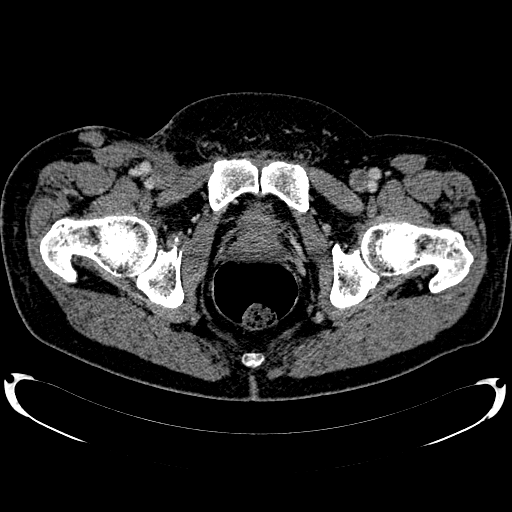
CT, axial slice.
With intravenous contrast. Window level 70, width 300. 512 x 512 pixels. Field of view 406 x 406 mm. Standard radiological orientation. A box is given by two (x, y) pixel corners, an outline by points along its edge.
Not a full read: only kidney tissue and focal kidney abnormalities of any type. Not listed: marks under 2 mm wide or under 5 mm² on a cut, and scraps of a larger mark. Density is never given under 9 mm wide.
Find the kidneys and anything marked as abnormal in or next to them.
The slice lies below the level of the kidneys, by about 20 cm; no kidney tissue is cut.